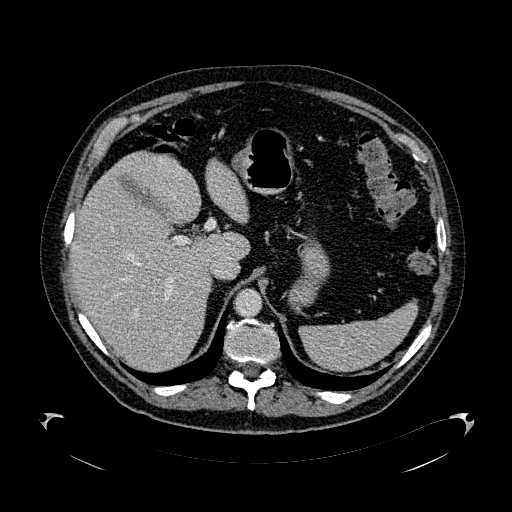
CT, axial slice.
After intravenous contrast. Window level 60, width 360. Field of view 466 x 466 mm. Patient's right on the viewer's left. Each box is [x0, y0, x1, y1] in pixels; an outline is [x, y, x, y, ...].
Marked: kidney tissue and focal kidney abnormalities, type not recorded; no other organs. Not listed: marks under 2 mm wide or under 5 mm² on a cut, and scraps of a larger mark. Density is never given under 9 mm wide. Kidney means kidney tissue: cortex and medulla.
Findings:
The slice lies above the level of the kidneys, by about 5 cm; no kidney tissue is cut.